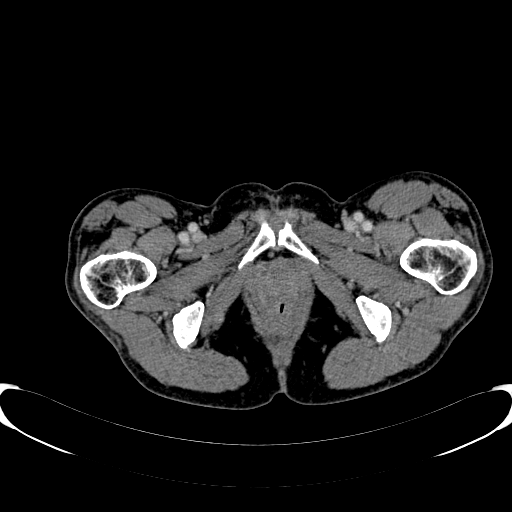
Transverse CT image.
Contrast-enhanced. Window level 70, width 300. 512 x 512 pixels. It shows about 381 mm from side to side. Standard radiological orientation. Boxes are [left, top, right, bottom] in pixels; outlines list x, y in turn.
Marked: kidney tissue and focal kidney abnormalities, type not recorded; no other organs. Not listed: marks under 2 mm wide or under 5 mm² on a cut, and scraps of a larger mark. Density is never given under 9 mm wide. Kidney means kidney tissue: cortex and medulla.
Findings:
The slice lies below the level of the kidneys, by roughly 17 cm; no kidney tissue is cut.